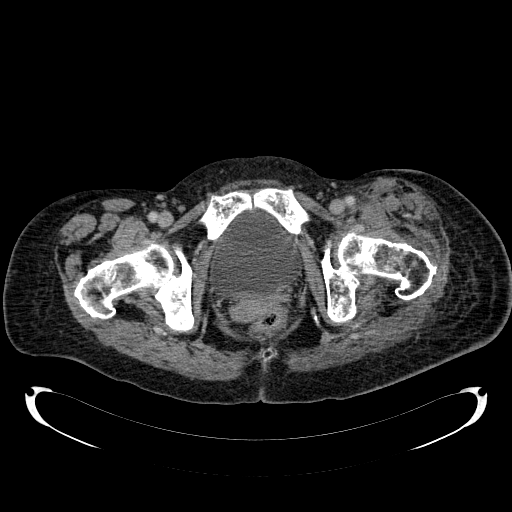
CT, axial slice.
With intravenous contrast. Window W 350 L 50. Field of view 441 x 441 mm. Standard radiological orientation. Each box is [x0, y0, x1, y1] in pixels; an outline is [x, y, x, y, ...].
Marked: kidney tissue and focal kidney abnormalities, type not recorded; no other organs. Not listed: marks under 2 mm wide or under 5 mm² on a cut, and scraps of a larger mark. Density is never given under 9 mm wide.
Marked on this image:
This slice is about 13 cm below the level of the kidneys and shows no kidney.